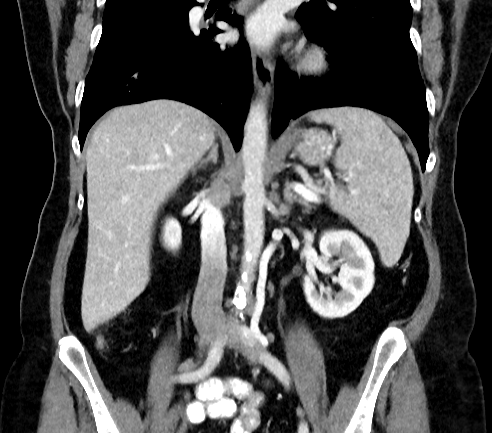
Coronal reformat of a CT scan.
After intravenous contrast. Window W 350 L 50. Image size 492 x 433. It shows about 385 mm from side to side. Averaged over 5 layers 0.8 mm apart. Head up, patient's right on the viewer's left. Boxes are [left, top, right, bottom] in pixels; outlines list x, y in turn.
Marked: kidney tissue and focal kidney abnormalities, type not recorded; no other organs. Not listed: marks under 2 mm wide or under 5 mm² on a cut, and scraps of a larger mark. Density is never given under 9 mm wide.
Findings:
Right kidney tissue: outline [170, 217, 177, 220, 182, 229, 181, 234, 182, 242, 179, 248, 176, 251, 173, 251, 163, 241, 163, 234, 164, 229, 166, 226, 166, 222, 167, 219]. Left kidney tissue: outline [330, 230, 347, 230, 354, 233, 368, 248, 374, 262, 375, 281, 371, 291, 365, 297, 359, 307, 345, 316, 339, 318, 327, 318, 316, 311, 308, 301, 307, 295, 302, 284, 303, 280, 308, 277, 315, 283, 316, 289, 325, 298, 329, 298, 336, 295, 341, 289, 341, 286, 335, 280, 339, 272, 341, 265, 335, 262, 337, 259, 336, 258, 327, 258, 320, 249, 320, 238, 325, 232].
No focal abnormality is marked in either kidney on this image.